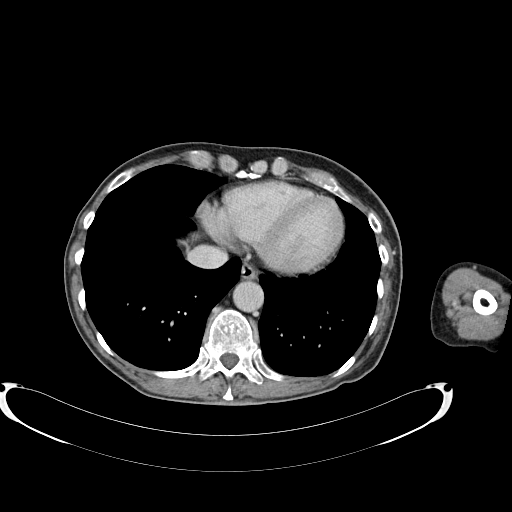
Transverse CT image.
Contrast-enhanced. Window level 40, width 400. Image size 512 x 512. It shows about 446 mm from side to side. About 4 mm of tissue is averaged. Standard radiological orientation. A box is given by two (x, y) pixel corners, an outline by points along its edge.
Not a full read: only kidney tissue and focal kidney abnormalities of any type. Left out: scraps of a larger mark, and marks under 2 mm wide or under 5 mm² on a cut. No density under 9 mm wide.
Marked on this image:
This slice is about 6 cm above the level of the kidneys and shows no kidney.